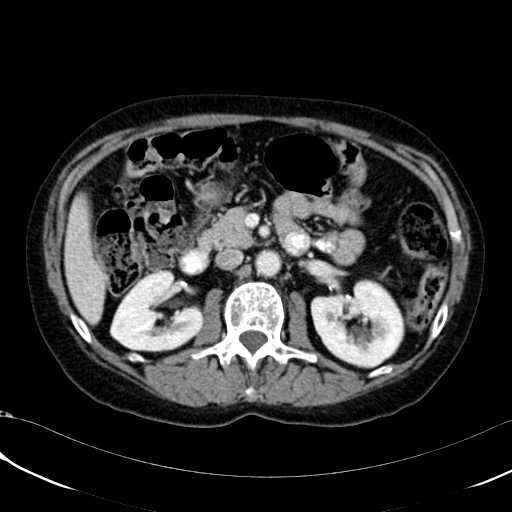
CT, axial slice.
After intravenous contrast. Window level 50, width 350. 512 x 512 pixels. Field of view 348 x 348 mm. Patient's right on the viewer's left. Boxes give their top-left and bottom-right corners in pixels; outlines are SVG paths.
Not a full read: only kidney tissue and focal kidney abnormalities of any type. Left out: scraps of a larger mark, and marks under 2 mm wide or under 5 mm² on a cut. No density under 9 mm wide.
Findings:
Right kidney x1=108 y1=270 x2=205 y2=353, cut through its interpolar region. Left kidney x1=309 y1=279 x2=405 y2=369.
No focal abnormality is marked in either kidney on this image.